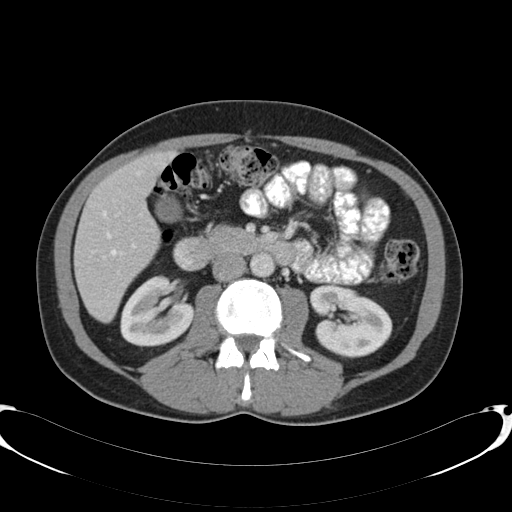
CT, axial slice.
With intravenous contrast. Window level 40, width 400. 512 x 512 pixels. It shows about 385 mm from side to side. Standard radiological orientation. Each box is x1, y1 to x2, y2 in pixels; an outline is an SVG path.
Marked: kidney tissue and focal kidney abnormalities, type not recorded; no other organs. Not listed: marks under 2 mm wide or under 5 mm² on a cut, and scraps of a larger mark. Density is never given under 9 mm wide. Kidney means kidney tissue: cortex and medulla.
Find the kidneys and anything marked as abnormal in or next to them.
Right kidney x1=119 y1=275 x2=195 y2=348, cut through its mid portion. The left renal parenchyma is at x1=308 y1=283 x2=394 y2=358, at the level of its mid portion.
No focal abnormality is marked in either kidney on this image.